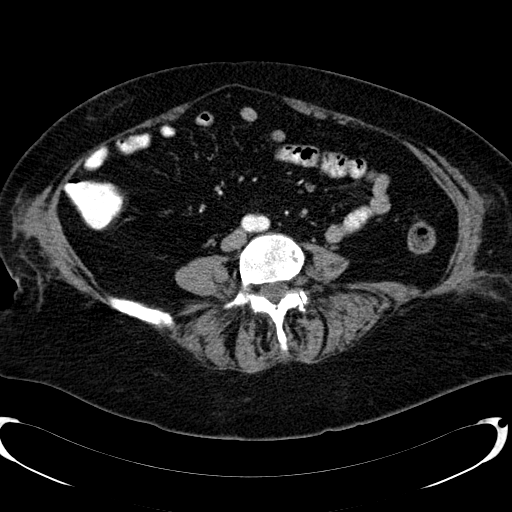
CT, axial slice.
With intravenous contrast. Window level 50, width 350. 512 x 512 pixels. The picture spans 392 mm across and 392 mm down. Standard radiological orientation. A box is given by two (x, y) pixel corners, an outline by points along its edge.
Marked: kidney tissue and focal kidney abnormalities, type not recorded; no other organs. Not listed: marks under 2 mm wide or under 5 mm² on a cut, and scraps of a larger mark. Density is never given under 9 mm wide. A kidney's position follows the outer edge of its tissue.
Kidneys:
The slice lies below the level of the kidneys, by roughly 3 cm; no kidney tissue is cut.